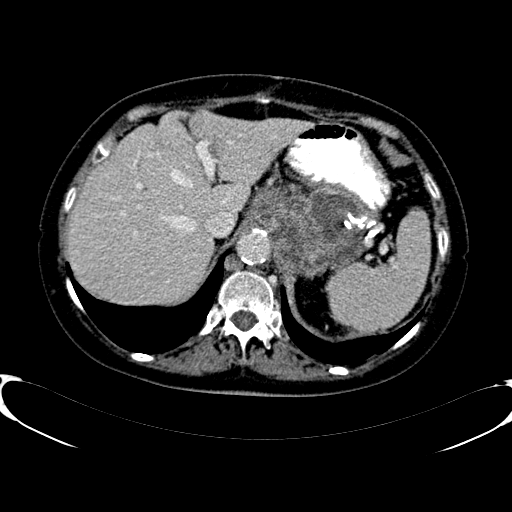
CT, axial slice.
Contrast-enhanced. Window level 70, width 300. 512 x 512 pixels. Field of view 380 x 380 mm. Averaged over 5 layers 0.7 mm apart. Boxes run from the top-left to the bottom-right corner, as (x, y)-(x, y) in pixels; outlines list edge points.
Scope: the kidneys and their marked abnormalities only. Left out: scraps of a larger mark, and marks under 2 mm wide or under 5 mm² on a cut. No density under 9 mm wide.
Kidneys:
The slice lies above the level of the kidney, by about 5 cm; no kidney tissue is cut.